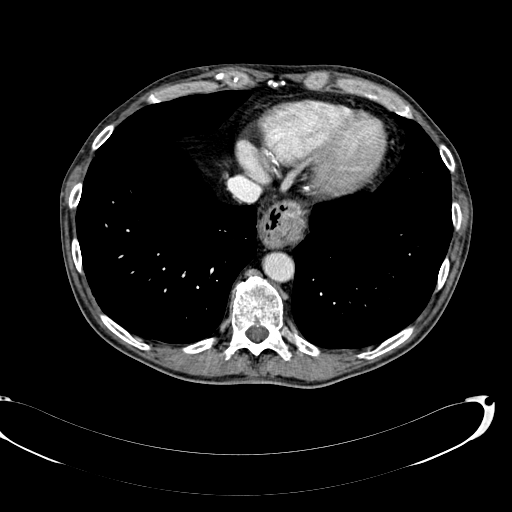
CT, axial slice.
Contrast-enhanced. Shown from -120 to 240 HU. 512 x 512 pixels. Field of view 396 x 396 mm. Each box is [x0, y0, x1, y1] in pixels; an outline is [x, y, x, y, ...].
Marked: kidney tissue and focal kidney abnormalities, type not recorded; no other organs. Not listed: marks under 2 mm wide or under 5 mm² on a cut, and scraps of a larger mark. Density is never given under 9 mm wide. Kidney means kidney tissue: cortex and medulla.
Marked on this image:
The slice lies above the level of the kidney, by about 5 cm; no kidney tissue is cut.